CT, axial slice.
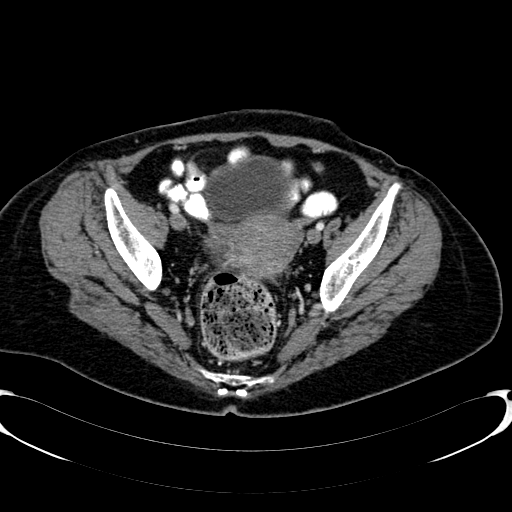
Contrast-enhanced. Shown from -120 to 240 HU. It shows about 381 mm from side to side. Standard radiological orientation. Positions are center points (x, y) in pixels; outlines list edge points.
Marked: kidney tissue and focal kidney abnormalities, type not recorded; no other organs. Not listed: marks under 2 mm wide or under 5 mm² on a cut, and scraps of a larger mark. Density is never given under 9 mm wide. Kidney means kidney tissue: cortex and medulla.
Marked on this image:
This slice is roughly 11 cm below the level of the kidneys and shows no kidney.